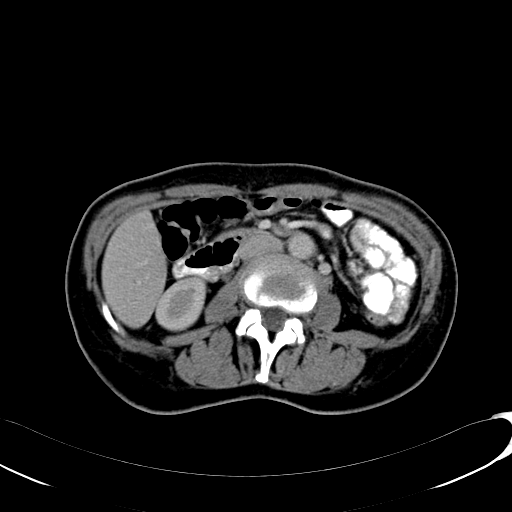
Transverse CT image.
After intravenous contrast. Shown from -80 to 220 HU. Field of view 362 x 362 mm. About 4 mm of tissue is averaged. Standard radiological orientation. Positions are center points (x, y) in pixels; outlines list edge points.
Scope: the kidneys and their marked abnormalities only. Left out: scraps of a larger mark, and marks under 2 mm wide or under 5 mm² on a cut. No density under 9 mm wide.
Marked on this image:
Right kidney tissue: outline (190, 276) (201, 276) (206, 286) (205, 301) (201, 313) (199, 314) (197, 321) (187, 330) (165, 330) (158, 324) (157, 321) (156, 310) (158, 301) (160, 300) (161, 296) (165, 291) (169, 289) (173, 284) (182, 279) (186, 279), at the level of its lower third. No left kidney on this image.
The right kidney shows no marked lesion here.